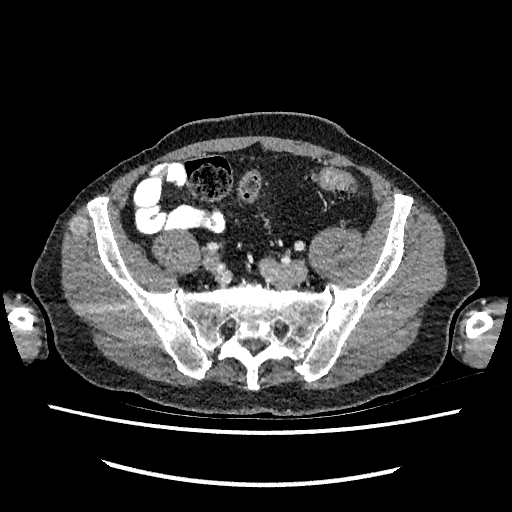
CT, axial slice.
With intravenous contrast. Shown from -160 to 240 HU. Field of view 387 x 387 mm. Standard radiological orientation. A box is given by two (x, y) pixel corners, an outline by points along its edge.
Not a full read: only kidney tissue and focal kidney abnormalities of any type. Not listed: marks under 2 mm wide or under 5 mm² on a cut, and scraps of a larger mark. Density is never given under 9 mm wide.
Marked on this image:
This slice is roughly 10 cm below the level of the kidney and shows no kidney.